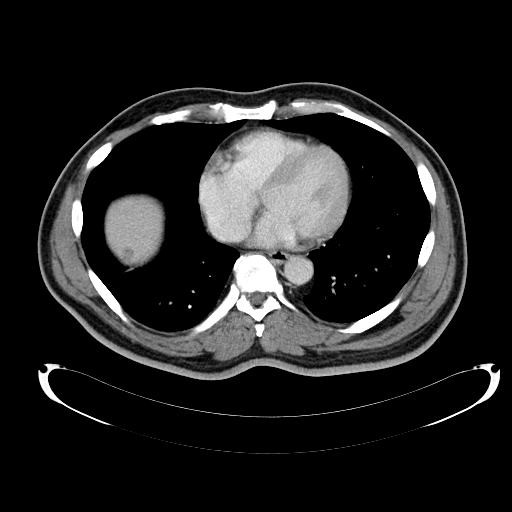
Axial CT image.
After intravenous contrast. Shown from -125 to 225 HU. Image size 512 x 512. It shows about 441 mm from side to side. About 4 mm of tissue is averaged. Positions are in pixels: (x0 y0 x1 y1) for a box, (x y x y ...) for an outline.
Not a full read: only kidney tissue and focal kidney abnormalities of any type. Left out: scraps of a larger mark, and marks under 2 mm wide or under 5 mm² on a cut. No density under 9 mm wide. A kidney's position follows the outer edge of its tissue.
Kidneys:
No kidney is on this slice, which lies roughly 8 cm above the level of the kidneys.